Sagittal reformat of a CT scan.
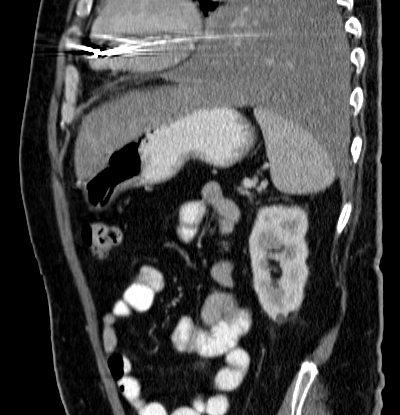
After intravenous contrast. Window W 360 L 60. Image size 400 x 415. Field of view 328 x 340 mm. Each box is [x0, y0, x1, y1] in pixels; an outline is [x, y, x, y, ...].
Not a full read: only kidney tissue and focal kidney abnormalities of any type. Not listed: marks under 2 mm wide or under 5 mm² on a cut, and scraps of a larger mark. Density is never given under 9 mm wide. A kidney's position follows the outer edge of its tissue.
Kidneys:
Left kidney tissue: [247, 204, 310, 324].
Focal abnormality of the left kidney, lower third, 1.0 x 0.8 cm, at [275, 312, 286, 325].